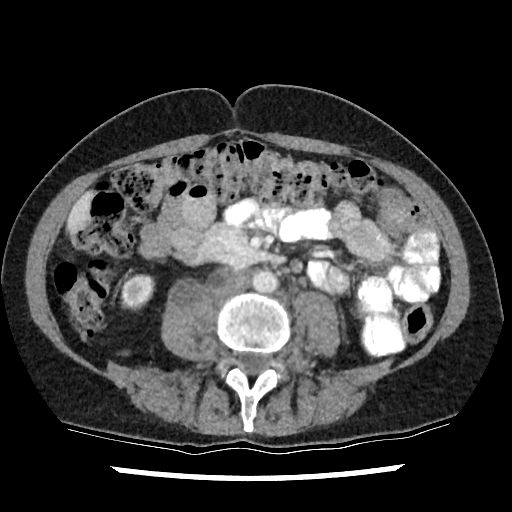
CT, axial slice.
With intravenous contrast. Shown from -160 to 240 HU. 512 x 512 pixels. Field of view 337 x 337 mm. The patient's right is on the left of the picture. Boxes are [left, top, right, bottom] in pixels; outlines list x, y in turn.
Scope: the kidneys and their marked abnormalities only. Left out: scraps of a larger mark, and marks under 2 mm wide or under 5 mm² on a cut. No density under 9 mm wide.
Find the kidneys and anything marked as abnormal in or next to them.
Right kidney [121, 273, 155, 310], cut through its lower third. This cut lies at the very end of the left kidney.
No focal abnormality is marked in the right kidney on this image.